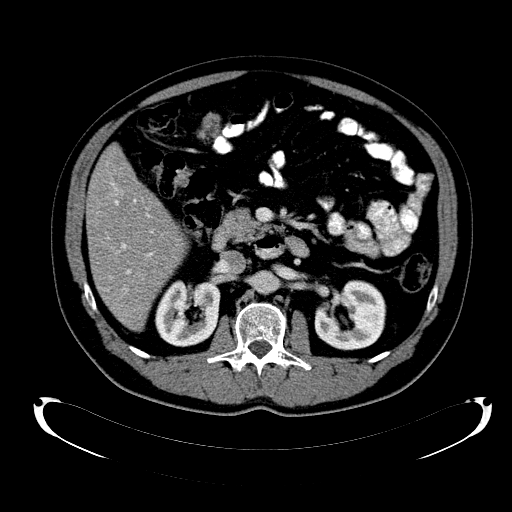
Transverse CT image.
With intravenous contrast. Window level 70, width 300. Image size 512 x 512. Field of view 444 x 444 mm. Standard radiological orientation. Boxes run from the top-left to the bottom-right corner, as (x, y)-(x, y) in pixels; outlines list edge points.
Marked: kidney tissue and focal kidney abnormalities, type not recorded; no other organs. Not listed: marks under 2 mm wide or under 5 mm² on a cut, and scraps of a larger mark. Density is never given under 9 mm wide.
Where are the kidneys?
Right kidney (154, 279)-(222, 348). The left renal parenchyma is at (312, 279)-(387, 352).
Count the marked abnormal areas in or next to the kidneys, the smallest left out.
None.
No focal abnormality is marked in either kidney on this image.